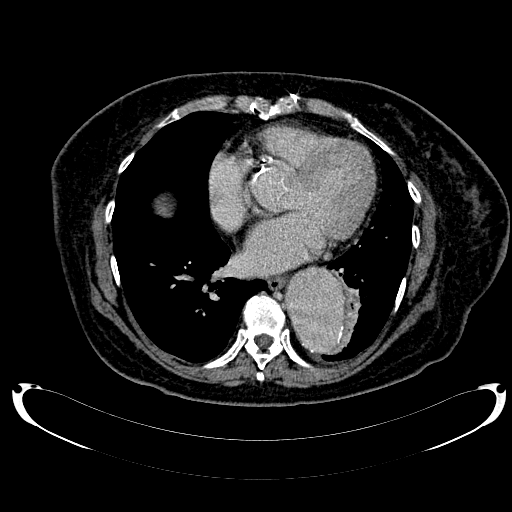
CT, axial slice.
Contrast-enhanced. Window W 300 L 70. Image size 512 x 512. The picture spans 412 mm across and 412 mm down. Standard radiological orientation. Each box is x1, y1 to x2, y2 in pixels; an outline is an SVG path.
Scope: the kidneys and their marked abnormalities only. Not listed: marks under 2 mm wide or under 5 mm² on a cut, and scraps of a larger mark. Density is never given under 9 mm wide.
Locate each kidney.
This slice is roughly 9 cm above the level of the kidneys and shows no kidney.
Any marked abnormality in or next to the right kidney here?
No.
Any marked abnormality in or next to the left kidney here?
No.